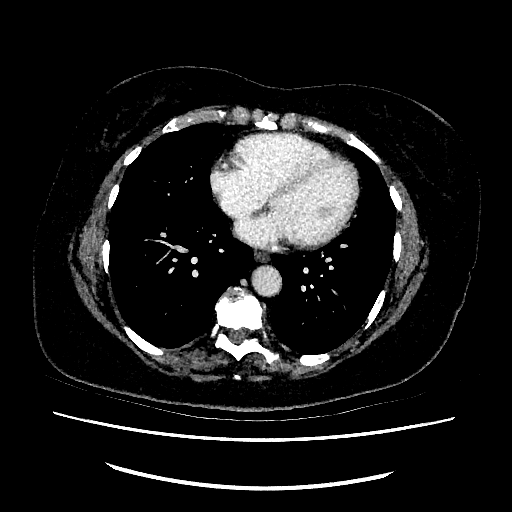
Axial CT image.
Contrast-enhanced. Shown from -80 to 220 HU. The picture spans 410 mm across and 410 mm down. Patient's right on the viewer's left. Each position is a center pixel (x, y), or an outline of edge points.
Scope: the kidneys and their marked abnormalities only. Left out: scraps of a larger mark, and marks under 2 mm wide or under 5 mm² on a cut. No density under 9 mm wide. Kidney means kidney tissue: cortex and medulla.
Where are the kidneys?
This slice is about 9 cm above the level of the kidneys and shows no kidney.
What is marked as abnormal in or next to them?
None.